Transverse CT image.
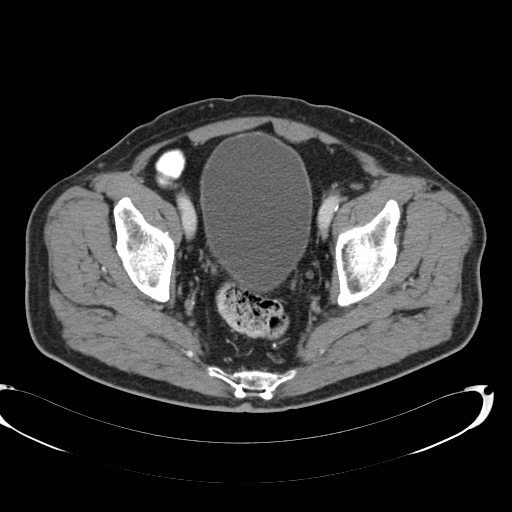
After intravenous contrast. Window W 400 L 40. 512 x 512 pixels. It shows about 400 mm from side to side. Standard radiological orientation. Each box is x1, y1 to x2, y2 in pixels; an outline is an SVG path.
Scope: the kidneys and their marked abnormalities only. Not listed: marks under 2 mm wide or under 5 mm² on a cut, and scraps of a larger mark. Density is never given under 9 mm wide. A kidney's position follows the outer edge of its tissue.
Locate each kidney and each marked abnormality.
This slice is roughly 13 cm below the level of the kidney and shows no kidney.